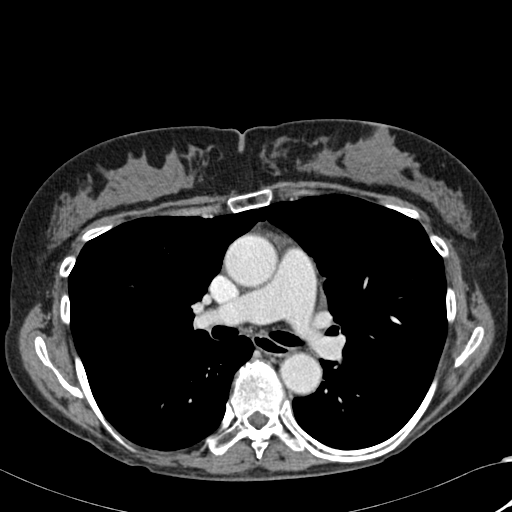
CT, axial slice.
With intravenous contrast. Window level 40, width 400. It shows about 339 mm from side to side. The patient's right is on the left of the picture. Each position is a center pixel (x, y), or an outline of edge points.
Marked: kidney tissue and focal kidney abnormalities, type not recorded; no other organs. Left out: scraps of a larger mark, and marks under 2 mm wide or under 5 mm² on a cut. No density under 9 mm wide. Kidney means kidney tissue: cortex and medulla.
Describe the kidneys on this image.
No kidney is on this slice, which lies roughly 15 cm above the level of the kidney.